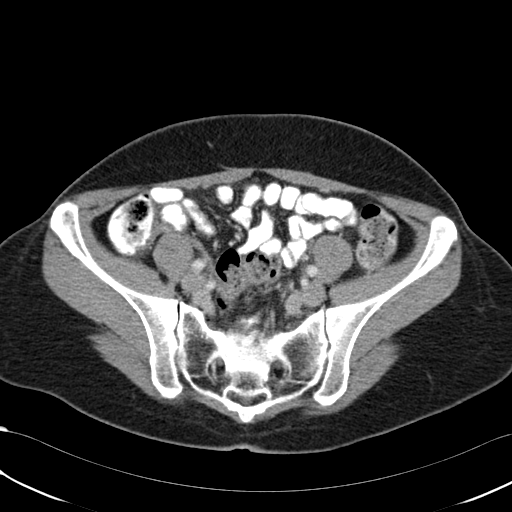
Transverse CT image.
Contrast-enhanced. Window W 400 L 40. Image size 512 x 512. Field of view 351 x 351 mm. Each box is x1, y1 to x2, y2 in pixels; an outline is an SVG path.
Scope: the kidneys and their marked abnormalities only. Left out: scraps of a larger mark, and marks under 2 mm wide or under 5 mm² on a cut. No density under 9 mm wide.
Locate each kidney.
The slice lies below the level of the kidneys, by about 8 cm; no kidney tissue is cut.
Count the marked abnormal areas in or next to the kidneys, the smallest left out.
None.